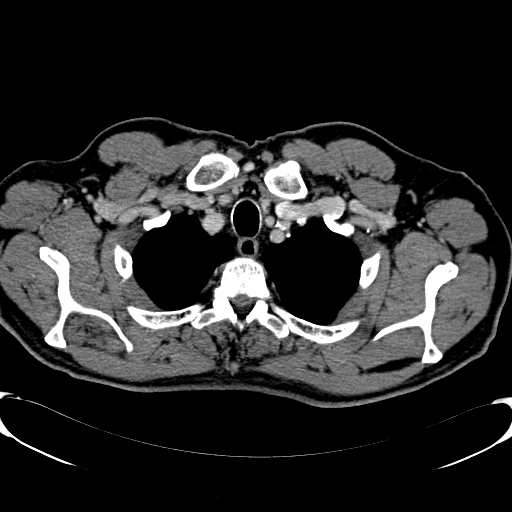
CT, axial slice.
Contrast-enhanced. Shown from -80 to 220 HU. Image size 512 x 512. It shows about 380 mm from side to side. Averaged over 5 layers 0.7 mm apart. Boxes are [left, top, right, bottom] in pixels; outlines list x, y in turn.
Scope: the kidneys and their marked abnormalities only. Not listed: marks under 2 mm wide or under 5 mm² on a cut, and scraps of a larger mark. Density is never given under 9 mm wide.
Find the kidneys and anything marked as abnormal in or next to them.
This slice is roughly 26 cm above the level of the kidneys and shows no kidney.